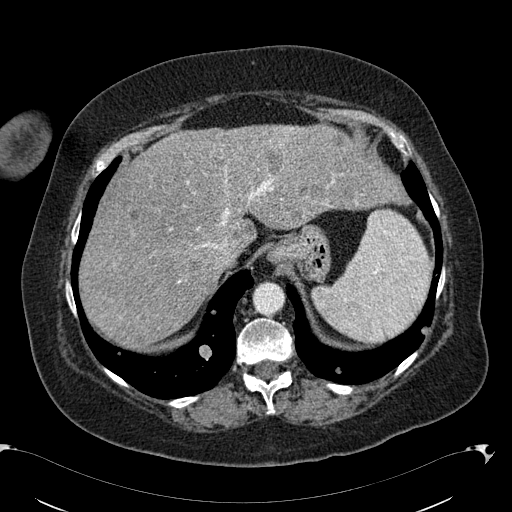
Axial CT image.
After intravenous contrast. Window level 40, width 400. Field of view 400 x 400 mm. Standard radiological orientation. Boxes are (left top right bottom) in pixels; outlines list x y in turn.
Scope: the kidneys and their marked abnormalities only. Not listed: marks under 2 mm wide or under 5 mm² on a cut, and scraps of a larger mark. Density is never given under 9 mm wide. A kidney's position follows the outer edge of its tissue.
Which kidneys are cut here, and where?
This slice is less than 3 cm above the level of the kidneys and shows no kidney.
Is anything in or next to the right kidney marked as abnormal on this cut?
No.
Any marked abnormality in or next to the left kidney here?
No.